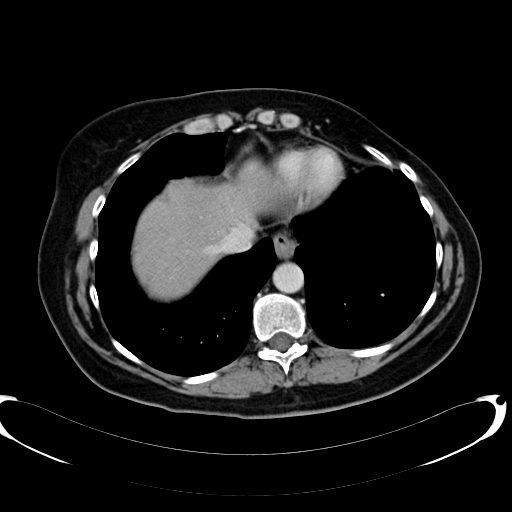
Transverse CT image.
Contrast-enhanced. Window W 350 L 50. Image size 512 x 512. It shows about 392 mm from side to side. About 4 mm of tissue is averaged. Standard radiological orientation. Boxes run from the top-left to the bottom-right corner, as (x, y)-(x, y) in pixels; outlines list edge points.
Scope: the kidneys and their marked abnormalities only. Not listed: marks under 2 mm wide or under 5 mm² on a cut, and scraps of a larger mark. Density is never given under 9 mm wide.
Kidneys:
The slice lies above the level of the kidneys, by roughly 4 cm; no kidney tissue is cut.